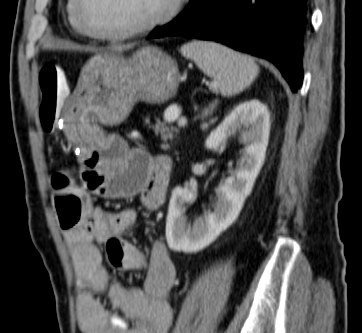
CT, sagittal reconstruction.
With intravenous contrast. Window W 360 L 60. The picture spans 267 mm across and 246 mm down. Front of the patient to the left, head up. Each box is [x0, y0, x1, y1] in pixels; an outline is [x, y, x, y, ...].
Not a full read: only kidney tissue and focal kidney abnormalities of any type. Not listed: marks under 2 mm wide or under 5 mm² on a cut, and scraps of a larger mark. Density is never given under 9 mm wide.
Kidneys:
The left renal parenchyma is at [163, 97, 273, 256].